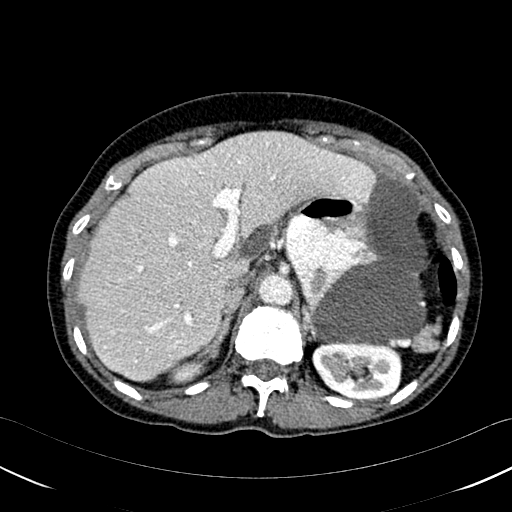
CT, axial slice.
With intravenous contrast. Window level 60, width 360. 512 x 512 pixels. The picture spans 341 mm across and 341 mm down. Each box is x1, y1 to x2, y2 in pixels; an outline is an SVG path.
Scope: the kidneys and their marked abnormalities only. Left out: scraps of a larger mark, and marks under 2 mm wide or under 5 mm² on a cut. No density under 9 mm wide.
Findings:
Right kidney x1=172 y1=361 x2=205 y2=382, cut through its upper pole. Left kidney tissue: x1=311 y1=341 x2=403 y2=401, at the level of its upper pole.
No lesion is recorded in either kidney on this cut.